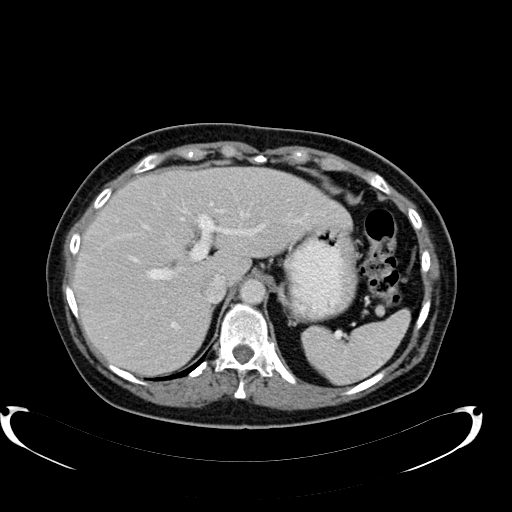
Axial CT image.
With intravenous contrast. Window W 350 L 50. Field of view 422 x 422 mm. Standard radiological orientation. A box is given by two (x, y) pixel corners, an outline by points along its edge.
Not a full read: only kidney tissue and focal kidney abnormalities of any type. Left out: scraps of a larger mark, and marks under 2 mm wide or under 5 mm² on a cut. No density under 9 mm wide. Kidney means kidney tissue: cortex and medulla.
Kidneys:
This slice is less than 3 cm above the level of the kidneys and shows no kidney.